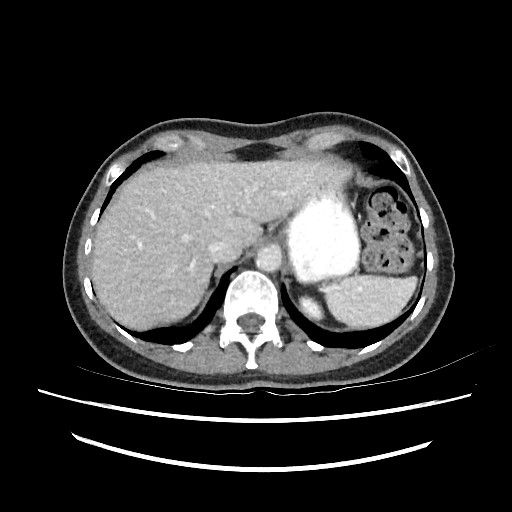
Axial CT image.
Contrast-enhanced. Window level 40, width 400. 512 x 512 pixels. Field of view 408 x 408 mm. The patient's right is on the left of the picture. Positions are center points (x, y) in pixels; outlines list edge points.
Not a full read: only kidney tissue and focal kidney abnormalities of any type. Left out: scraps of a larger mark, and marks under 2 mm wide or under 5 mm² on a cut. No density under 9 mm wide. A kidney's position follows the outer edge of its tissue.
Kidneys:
No right kidney on this image. Left kidney tissue: outline (305, 297) (312, 297) (318, 301) (322, 309) (322, 316) (321, 317) (318, 318) (317, 317) (312, 317) (305, 312) (302, 307) (302, 300), at the level of its upper pole.
No focal abnormality is marked in the left kidney on this image.